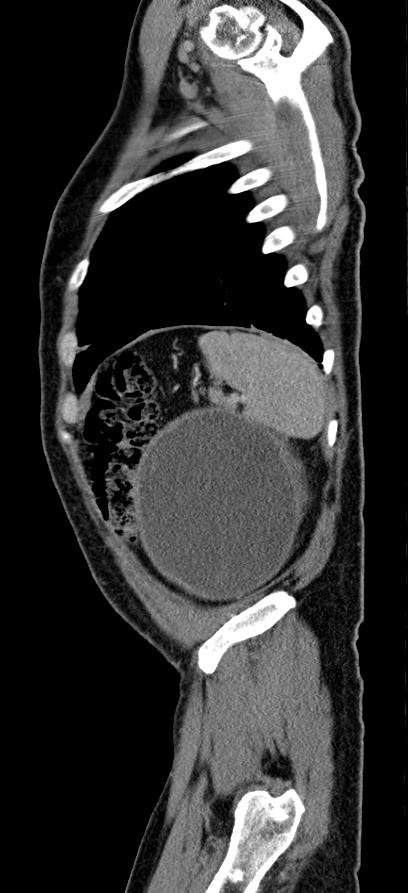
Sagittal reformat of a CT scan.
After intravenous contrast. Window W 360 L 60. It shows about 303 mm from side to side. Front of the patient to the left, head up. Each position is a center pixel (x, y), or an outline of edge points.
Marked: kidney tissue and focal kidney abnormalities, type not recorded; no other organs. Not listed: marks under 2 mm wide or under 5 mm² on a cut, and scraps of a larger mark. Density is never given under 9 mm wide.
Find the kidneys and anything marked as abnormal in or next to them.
Left kidney tissue: outline (272, 435) (291, 443) (294, 446) (302, 462) (307, 477) (307, 484) (305, 491) (304, 505) (300, 512) (293, 491) (290, 473) (283, 456) (273, 440).
Focal abnormality of the left kidney, 143 by 120 mm, outline (211, 407) (226, 408) (235, 411) (258, 424) (270, 433) (281, 451) (290, 472) (293, 489) (299, 508) (298, 534) (293, 551) (285, 567) (270, 582) (266, 585) (257, 588) (254, 593) (235, 598) (204, 598) (201, 596) (190, 594) (180, 586) (170, 581) (161, 573) (160, 570) (151, 561) (147, 553) (145, 544) (139, 534) (136, 523) (136, 507) (134, 496) (135, 476) (141, 459) (150, 444) (166, 426) (180, 416) (194, 410); attenuation near 10 HU, close to water in density.